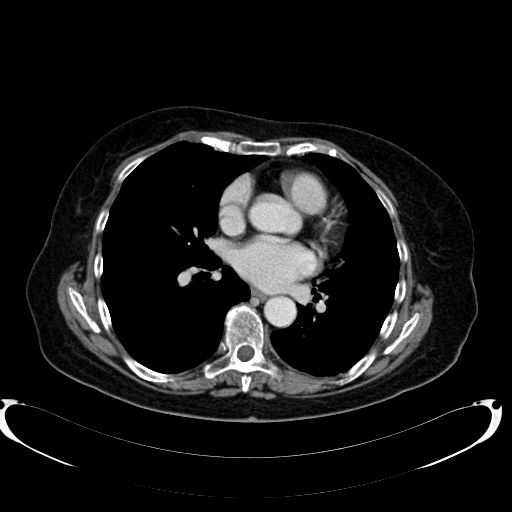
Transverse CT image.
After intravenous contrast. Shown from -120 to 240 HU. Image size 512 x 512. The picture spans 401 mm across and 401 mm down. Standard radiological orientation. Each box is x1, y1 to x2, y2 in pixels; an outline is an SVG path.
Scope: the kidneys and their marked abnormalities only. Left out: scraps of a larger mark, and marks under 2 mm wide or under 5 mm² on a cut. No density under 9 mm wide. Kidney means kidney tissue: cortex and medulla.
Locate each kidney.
This slice is about 11 cm above the level of the kidneys and shows no kidney.
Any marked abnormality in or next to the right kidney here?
No.
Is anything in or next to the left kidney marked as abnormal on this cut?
No.